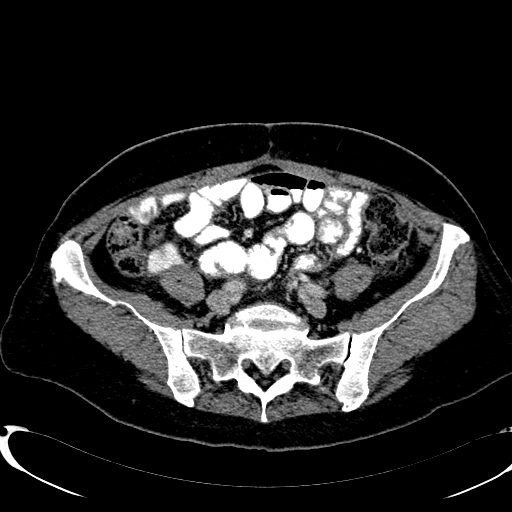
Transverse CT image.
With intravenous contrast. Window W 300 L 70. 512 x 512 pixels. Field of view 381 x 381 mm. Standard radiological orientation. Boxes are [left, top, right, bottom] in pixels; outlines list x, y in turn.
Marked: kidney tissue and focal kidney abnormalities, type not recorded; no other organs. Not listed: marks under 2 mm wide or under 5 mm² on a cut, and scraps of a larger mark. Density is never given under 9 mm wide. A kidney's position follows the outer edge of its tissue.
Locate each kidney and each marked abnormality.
The slice lies below the level of the kidneys, by about 6 cm; no kidney tissue is cut.